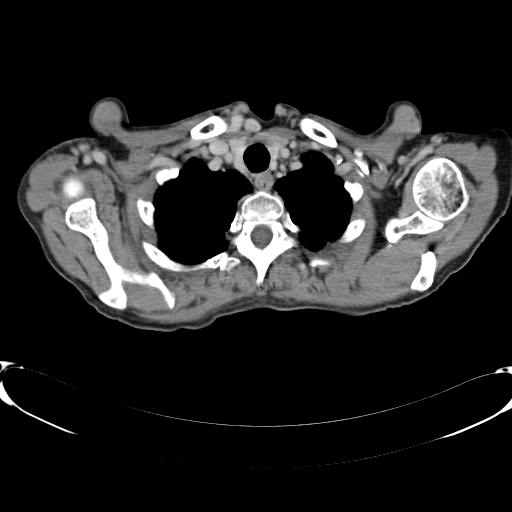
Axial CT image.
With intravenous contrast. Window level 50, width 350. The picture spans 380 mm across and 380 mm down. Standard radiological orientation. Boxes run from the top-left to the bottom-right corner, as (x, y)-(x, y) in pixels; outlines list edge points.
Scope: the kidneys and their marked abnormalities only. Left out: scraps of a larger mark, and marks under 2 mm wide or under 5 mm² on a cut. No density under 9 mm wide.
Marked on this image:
The slice lies above the level of the kidneys, by about 21 cm; no kidney tissue is cut.